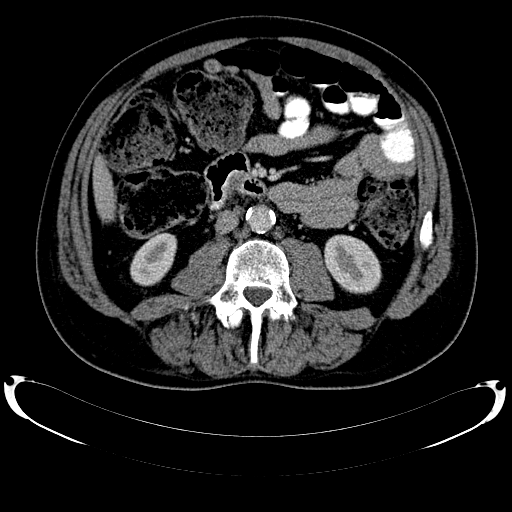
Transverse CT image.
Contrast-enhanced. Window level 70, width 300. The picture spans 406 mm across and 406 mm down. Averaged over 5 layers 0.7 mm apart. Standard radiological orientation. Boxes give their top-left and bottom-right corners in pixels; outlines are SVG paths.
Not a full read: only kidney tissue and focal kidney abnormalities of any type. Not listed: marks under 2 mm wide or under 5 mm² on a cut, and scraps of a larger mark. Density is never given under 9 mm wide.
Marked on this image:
Right kidney x1=129 y1=231 x2=178 y2=288, cut through its lower third. Left kidney x1=323 y1=233 x2=382 y2=295; the slice crosses its lower third.
No focal abnormality is marked in either kidney on this image.